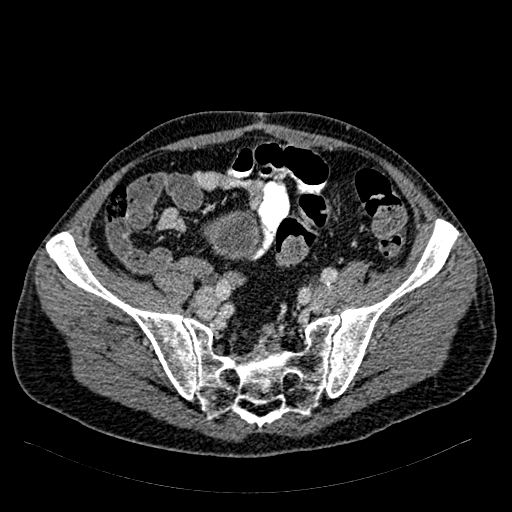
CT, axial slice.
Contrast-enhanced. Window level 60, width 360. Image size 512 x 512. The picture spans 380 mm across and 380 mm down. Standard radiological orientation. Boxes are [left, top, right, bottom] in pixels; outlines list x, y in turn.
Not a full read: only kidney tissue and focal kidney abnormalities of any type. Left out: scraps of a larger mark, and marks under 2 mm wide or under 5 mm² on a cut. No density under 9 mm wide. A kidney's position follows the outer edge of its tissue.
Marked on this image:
The slice lies below the level of the kidneys, by roughly 8 cm; no kidney tissue is cut.